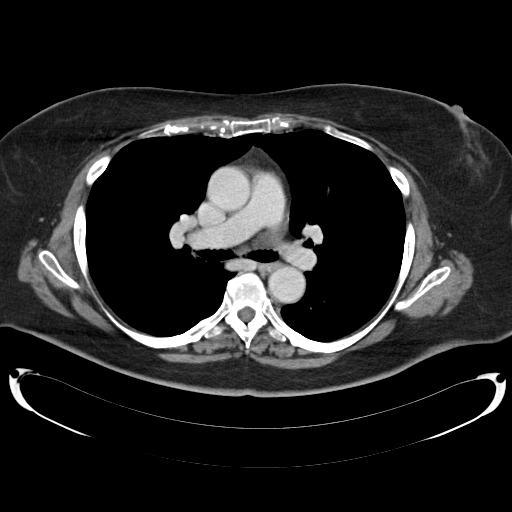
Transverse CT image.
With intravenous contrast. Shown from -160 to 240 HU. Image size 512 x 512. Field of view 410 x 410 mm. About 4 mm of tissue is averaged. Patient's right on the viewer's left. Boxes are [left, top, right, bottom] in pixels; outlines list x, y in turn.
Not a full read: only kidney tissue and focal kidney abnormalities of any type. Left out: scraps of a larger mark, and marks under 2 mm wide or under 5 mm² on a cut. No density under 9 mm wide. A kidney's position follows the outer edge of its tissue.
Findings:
The slice lies above the level of the kidney, by about 21 cm; no kidney tissue is cut.